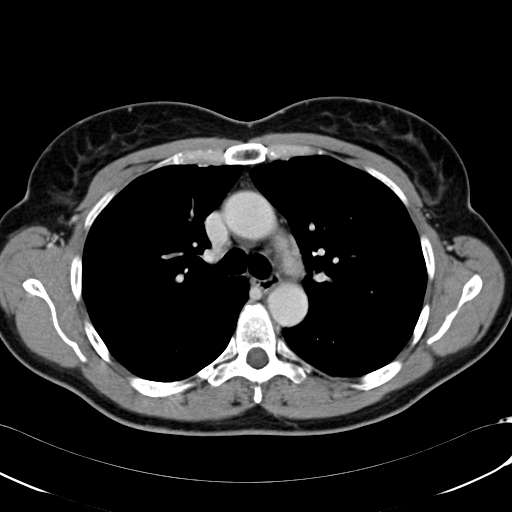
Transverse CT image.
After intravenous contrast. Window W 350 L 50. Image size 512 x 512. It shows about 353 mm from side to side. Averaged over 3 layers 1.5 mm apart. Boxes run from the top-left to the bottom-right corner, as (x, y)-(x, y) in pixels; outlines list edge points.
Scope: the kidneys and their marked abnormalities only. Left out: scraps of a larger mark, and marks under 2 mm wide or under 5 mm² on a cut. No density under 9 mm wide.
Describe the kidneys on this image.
No kidney is on this slice, which lies roughly 17 cm above the level of the kidneys.